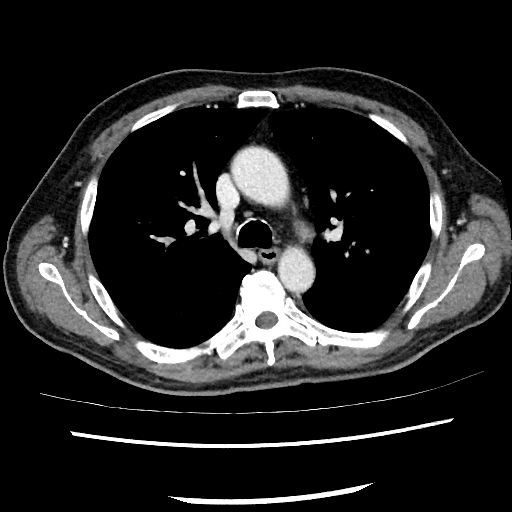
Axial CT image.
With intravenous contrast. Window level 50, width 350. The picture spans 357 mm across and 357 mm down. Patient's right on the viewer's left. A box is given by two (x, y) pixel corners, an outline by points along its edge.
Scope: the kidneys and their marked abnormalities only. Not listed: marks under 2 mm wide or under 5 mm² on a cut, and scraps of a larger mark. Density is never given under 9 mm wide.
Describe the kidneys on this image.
This slice is about 16 cm above the level of the kidneys and shows no kidney.